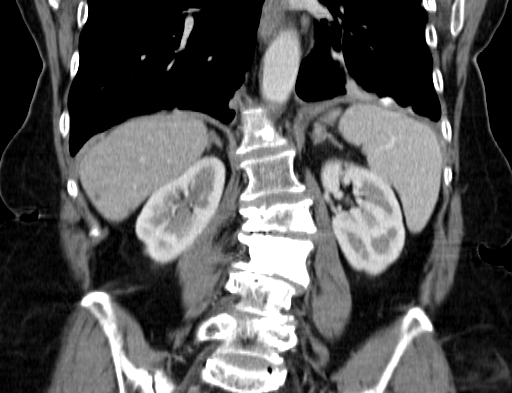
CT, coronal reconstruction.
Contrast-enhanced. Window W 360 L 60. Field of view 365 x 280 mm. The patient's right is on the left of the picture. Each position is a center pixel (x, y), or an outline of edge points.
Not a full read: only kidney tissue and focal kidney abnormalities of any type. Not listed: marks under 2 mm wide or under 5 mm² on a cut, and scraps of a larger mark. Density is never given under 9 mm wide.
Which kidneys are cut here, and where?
Right kidney tissue: outline (204, 158) (216, 158) (223, 164) (225, 169) (225, 181) (223, 191) (216, 212) (209, 222) (209, 224) (202, 232) (202, 234) (189, 250) (173, 260) (166, 263) (161, 263) (151, 257) (146, 250) (146, 247) (138, 237) (136, 233) (137, 218) (140, 215) (150, 196) (155, 191) (164, 184) (183, 173) (199, 160) (202, 160). Left kidney tissue: outline (329, 161) (338, 161) (343, 165) (354, 165) (378, 174) (382, 179) (389, 184) (398, 200) (398, 203) (401, 208) (401, 213) (403, 216) (405, 235) (403, 250) (396, 261) (379, 274) (369, 274) (367, 272) (357, 270) (352, 267) (346, 259) (335, 236) (333, 222) (335, 210) (341, 209) (348, 212) (352, 208) (359, 208) (360, 205) (364, 203) (364, 199) (360, 190) (357, 187) (353, 187) (353, 182) (351, 179) (339, 179) (339, 191) (337, 192) (328, 193) (325, 191) (322, 183) (322, 171) (324, 166).
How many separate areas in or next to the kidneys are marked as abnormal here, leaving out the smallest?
None to list on this cut.
The left kidney shows no marked focal abnormality here.